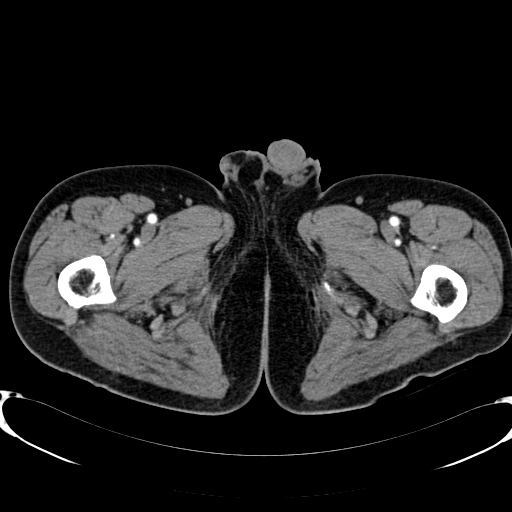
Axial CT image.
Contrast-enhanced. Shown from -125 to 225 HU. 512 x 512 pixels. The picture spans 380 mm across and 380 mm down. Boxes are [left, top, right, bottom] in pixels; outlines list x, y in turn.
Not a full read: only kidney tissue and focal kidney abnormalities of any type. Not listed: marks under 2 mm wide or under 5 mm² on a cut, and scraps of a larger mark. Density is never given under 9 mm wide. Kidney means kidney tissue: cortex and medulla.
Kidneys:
No kidney is on this slice, which lies about 27 cm below the level of the kidneys.